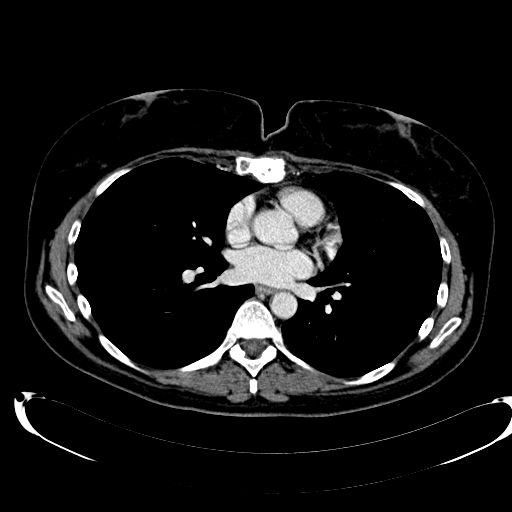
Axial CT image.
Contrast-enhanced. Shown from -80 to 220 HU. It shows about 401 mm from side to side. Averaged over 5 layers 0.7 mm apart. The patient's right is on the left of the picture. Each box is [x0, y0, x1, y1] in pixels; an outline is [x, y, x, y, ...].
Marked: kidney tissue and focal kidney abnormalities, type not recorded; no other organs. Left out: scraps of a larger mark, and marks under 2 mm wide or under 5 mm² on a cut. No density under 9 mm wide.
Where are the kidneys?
This slice is roughly 13 cm above the level of the kidneys and shows no kidney.
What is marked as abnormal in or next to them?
None.